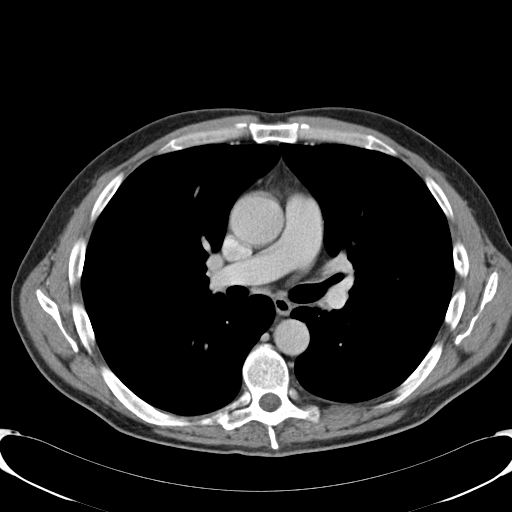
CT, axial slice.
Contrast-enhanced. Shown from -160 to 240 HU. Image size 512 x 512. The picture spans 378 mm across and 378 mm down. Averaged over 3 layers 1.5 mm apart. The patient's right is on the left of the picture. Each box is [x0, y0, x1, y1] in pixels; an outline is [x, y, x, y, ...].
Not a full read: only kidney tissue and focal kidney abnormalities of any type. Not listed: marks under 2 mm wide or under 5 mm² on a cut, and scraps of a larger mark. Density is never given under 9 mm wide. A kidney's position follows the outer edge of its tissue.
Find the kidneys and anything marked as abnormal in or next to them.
The slice lies above the level of the kidney, by roughly 16 cm; no kidney tissue is cut.